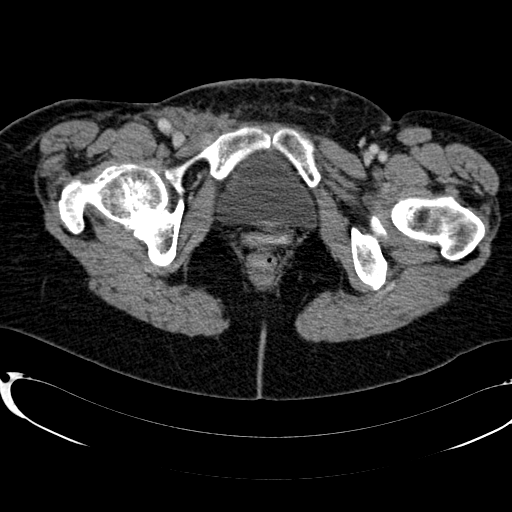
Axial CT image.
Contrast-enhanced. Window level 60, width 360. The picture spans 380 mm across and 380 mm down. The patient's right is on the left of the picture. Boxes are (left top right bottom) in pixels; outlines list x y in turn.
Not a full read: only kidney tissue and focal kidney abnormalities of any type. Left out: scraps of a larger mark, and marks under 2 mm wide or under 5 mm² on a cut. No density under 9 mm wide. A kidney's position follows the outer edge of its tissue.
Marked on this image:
No kidney is on this slice, which lies roughly 15 cm below the level of the kidneys.